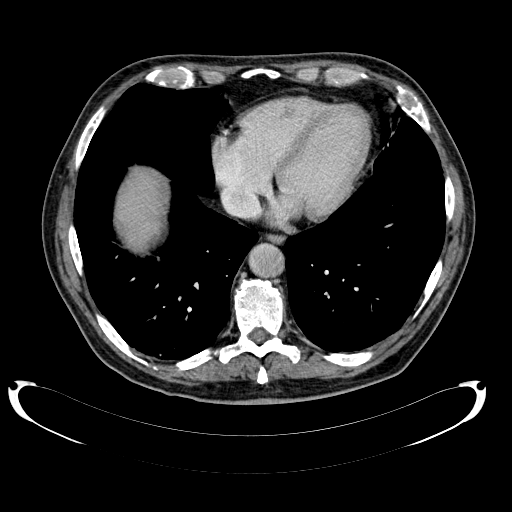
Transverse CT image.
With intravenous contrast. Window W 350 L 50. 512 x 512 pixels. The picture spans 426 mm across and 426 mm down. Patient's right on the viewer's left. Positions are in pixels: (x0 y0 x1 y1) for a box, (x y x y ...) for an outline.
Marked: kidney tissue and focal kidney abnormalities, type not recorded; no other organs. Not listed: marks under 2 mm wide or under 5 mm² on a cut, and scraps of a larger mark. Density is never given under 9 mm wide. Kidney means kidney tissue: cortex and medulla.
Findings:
This slice is roughly 6 cm above the level of the kidneys and shows no kidney.